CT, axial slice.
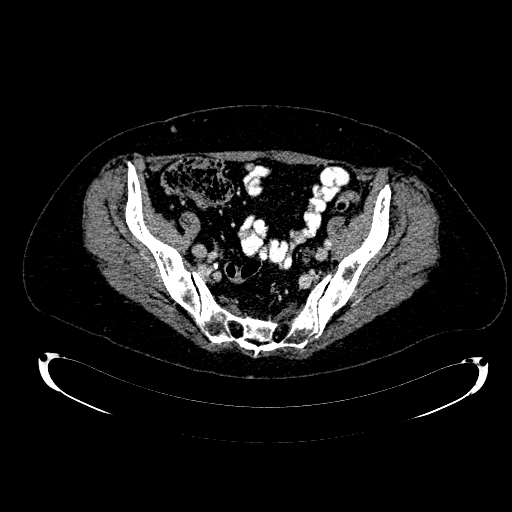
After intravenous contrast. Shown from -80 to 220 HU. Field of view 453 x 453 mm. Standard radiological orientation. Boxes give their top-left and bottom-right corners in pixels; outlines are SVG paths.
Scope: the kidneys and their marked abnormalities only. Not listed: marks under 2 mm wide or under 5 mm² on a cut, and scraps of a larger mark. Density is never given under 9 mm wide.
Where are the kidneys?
This slice is roughly 8 cm below the level of the kidneys and shows no kidney.
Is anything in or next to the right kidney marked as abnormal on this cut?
No.
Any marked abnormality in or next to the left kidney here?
No.